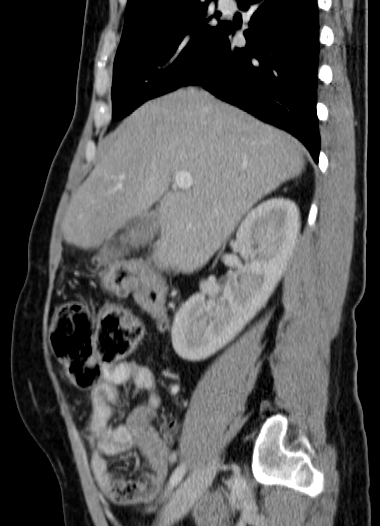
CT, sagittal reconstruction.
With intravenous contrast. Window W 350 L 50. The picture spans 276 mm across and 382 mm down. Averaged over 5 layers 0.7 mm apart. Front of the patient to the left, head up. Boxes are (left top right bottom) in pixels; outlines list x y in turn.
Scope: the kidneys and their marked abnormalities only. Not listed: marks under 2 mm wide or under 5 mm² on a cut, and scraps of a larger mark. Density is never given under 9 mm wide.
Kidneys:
Right kidney tissue: outline (280 196 285 198 290 198 295 202 299 207 299 213 301 218 300 236 298 239 297 247 294 250 294 254 288 264 290 267 288 272 281 278 277 284 268 303 235 336 230 343 216 354 203 361 187 361 181 359 176 354 173 348 171 331 174 318 180 311 182 304 190 295 195 293 200 293 206 300 209 295 217 291 221 291 230 280 231 275 236 271 236 269 241 265 247 263 239 255 239 250 236 242 237 229 250 211 263 200 266 200 268 198 277 198).
No focal abnormality is marked in the right kidney on this image.